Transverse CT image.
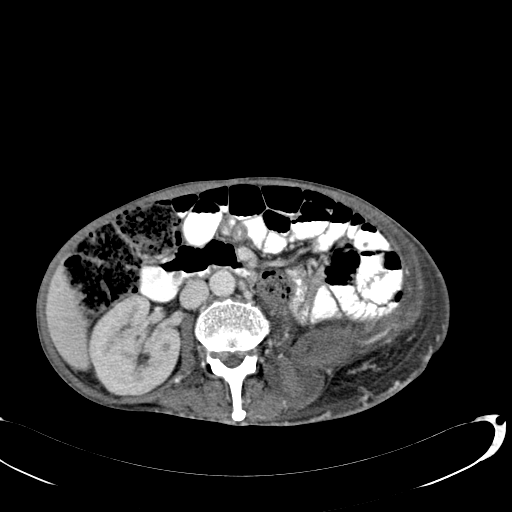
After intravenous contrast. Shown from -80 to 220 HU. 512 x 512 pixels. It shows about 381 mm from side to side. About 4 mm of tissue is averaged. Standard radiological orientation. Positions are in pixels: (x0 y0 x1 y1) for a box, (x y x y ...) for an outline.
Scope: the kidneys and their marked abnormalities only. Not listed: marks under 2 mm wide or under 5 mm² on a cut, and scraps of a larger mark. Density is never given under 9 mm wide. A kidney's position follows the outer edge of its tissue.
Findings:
Right kidney tissue: outline (131 296 145 298 148 300 150 304 148 317 143 322 144 336 142 348 137 356 137 365 139 367 141 367 146 364 155 342 161 333 166 329 178 329 180 336 180 349 175 368 169 378 156 388 141 395 123 396 112 393 100 381 97 372 92 364 89 349 91 337 96 325 118 304); the slice crosses its mid portion. The left renal fossa holds no kidney.
No abnormality is recorded in the right kidney on this cut.